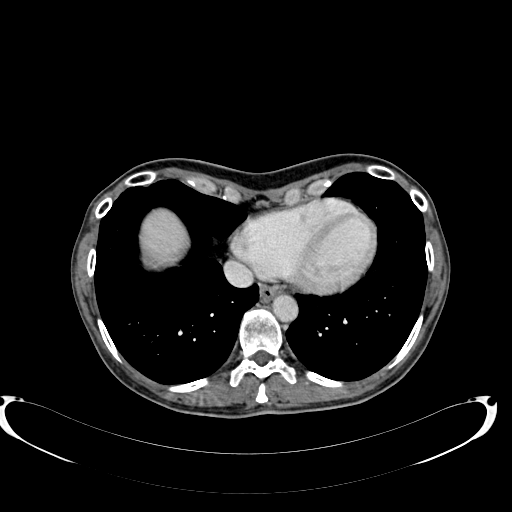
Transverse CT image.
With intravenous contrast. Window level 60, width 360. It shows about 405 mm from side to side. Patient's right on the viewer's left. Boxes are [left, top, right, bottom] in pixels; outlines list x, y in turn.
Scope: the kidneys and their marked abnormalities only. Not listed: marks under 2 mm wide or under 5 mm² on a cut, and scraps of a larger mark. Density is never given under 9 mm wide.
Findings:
The slice lies above the level of the kidney, by about 6 cm; no kidney tissue is cut.